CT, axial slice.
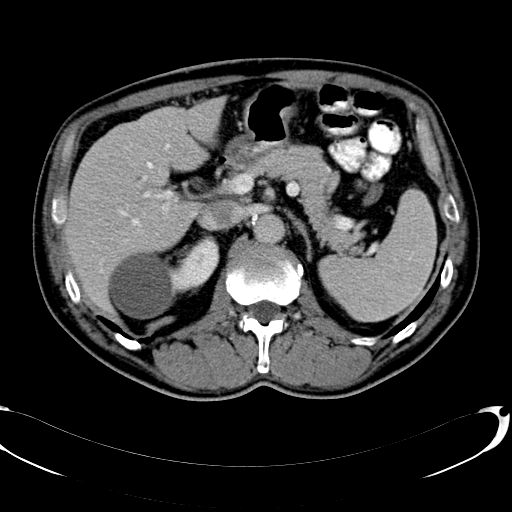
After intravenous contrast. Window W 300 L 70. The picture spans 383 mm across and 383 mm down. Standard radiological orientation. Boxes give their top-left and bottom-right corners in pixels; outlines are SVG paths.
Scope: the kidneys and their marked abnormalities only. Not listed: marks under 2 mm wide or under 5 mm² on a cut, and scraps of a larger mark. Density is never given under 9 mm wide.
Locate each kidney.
The right renal parenchyma is at x1=167 y1=237 x2=220 y2=295, cut through its upper third. No left kidney on this image.
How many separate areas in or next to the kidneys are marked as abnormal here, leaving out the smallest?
One.
The right kidney has a focal lesion of 51 by 51 mm, lateral part, outline M143 252H154L162 261L167 262L169 265V271L175 298L172 303L161 312L154 315L146 316L144 318H135L127 315L113 304L108 295V288L110 276L116 266L122 260L130 255H135Z; mean about 30 HU, darker than the nearby kidney tissue (about 110 HU).